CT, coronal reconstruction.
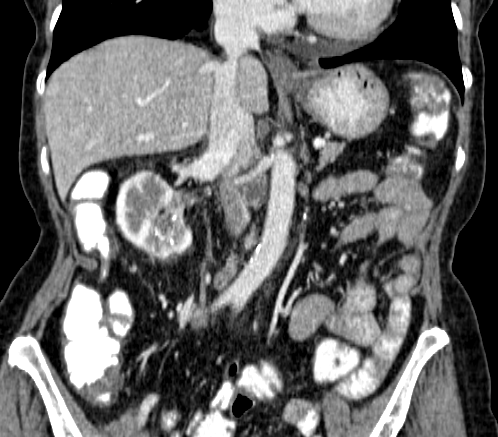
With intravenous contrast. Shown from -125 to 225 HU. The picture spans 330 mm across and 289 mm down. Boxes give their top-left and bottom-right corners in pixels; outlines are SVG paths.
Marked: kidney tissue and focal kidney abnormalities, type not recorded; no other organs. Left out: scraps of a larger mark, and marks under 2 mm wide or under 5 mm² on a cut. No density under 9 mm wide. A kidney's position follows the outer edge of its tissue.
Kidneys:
The right renal parenchyma is at x1=114 y1=170 x2=194 y2=260. The left kidney is not seen on this cut.
The right kidney shows no marked abnormality here.